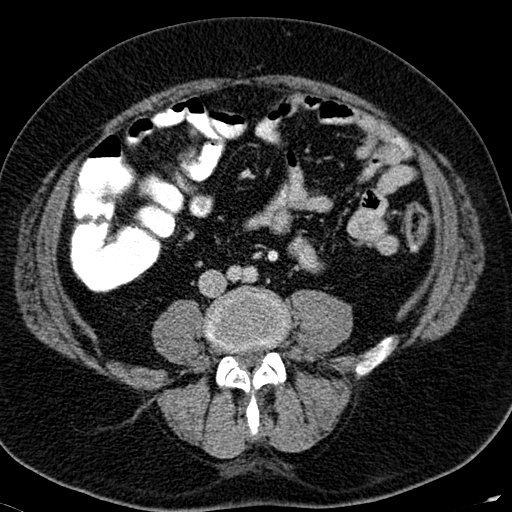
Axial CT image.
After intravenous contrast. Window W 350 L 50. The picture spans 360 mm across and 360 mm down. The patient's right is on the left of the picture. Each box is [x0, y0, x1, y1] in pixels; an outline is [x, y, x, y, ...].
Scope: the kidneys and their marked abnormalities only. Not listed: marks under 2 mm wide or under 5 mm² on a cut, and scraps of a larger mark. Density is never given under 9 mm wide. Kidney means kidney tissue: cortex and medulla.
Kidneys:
No kidney is on this slice, which lies less than 3 cm below the level of the kidneys.